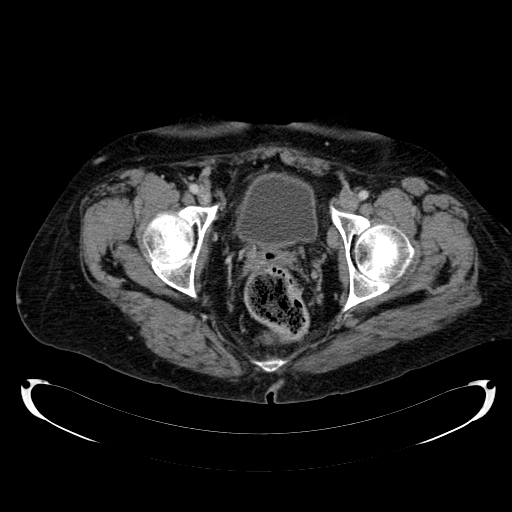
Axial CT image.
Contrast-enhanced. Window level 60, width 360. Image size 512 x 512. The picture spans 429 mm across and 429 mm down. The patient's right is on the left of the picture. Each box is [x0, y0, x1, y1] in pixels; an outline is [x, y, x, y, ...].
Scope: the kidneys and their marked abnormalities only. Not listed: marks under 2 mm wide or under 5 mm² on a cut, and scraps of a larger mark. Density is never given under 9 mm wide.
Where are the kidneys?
The slice lies below the level of the kidney, by about 16 cm; no kidney tissue is cut.
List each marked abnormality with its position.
None.